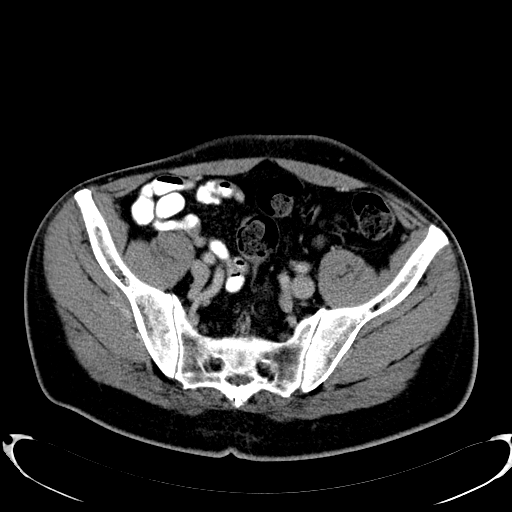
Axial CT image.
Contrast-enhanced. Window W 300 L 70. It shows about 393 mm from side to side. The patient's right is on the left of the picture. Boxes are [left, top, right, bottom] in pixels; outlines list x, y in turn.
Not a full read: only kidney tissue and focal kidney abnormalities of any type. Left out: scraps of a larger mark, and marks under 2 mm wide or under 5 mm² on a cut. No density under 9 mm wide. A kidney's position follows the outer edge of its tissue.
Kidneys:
No kidney is on this slice, which lies about 9 cm below the level of the kidneys.